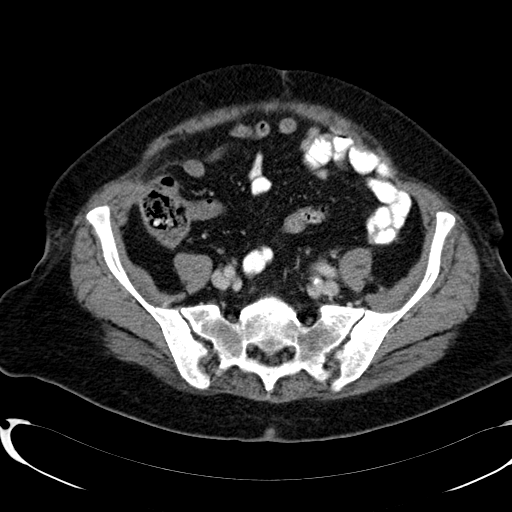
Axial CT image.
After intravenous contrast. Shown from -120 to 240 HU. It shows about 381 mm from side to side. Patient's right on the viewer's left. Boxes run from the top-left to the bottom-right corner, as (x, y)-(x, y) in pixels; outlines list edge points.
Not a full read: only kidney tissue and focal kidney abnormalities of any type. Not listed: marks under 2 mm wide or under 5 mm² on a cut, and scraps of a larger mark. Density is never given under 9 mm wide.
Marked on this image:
The slice lies below the level of the kidneys, by roughly 6 cm; no kidney tissue is cut.